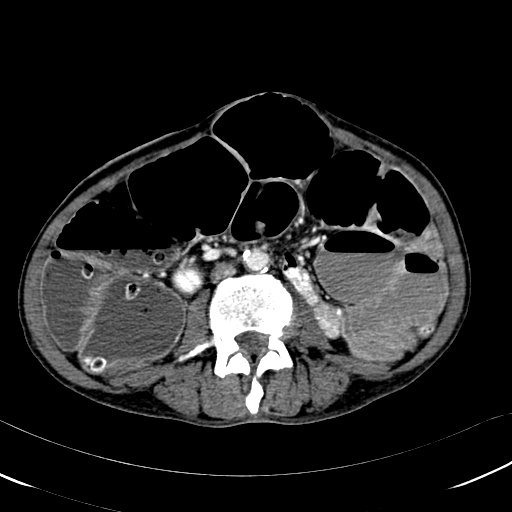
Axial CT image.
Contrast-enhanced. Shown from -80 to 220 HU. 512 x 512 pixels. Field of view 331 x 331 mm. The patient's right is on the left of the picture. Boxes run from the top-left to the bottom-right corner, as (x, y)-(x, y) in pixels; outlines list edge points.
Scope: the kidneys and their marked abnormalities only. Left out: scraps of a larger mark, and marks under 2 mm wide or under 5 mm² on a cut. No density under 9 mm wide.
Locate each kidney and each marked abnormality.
This slice is roughly 3 cm below the level of the kidneys and shows no kidney.